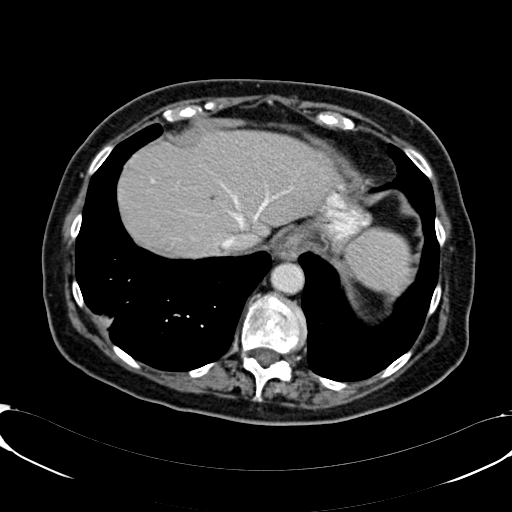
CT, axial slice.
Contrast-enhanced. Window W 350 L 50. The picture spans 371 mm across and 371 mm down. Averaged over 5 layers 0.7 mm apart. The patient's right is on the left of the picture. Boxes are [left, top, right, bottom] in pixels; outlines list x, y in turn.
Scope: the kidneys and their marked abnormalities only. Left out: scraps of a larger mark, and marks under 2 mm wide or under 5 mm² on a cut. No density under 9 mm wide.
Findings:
No kidney is on this slice, which lies less than 3 cm above the level of the kidneys.